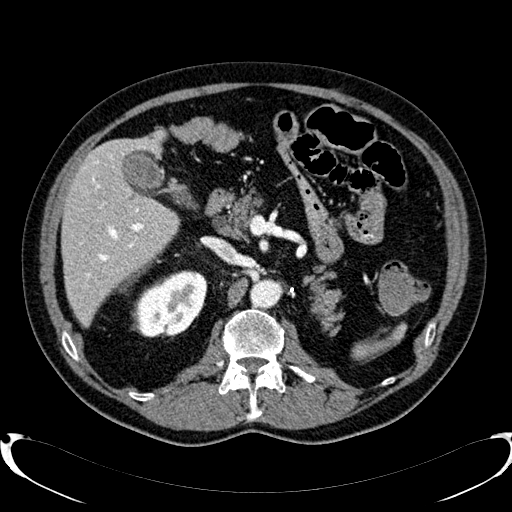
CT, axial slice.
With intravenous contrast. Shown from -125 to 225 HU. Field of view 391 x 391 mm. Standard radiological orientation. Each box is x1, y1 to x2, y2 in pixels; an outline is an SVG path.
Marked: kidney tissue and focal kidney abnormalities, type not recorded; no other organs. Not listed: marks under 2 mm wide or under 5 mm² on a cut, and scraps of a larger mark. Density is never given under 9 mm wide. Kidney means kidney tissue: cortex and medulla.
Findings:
The right renal parenchyma is at x1=134 y1=270 x2=209 y2=339, at the level of its upper pole. The left kidney is not seen on this cut.
| Finding | Site and notes | Size | Density | Location |
|---|---|---|---|---|
| focal abnormality, right kidney | under 5 mm on this cut | - | - | x1=163 y1=323 x2=169 y2=331 |